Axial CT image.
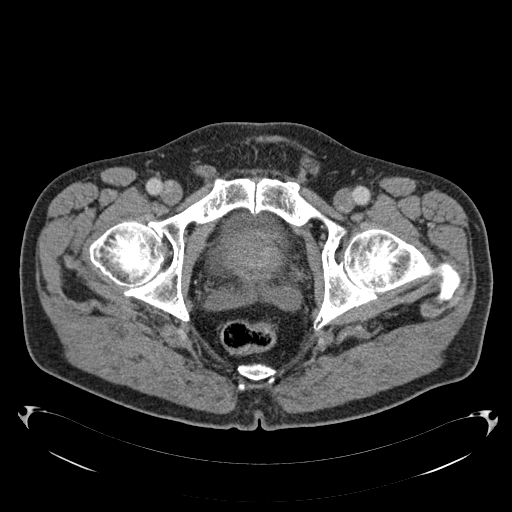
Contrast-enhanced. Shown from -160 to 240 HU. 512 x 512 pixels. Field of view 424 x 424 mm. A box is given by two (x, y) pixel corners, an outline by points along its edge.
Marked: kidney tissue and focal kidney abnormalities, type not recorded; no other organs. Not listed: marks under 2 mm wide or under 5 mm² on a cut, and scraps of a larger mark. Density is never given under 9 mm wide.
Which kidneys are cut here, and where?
No kidney is on this slice, which lies roughly 18 cm below the level of the kidney.
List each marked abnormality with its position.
None.